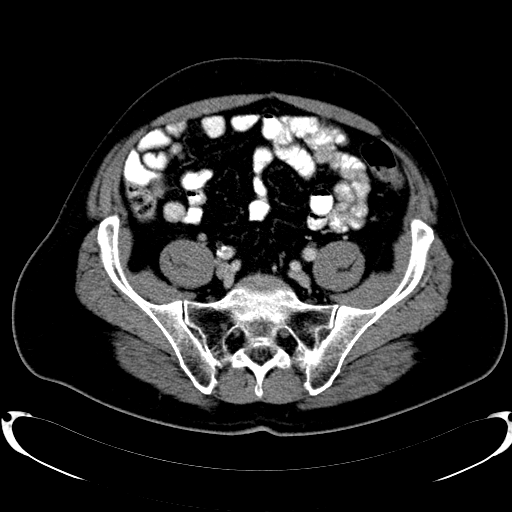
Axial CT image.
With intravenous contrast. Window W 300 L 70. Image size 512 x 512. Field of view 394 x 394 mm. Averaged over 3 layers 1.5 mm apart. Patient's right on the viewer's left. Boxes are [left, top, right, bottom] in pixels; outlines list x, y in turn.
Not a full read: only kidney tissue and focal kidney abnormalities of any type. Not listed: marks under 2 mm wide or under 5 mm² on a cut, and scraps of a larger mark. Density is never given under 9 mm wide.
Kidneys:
No kidney is on this slice, which lies roughly 8 cm below the level of the kidneys.